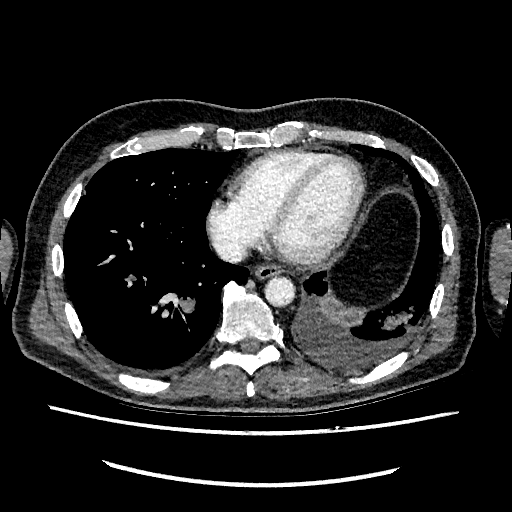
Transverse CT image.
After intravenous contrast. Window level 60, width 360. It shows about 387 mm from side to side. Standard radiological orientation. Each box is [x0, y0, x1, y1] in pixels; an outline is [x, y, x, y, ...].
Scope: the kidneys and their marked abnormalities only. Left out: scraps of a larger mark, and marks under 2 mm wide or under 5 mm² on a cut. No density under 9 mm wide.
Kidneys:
The slice lies above the level of the kidney, by about 8 cm; no kidney tissue is cut.